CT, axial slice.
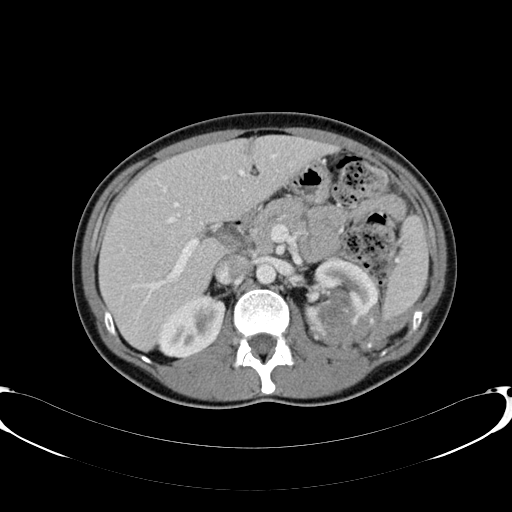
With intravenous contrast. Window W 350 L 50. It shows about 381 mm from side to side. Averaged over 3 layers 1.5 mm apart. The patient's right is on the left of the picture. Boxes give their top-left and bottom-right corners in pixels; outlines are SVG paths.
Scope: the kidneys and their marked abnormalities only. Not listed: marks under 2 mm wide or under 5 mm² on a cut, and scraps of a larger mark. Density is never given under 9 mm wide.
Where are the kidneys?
The right renal parenchyma is at x1=158 y1=296 x2=227 y2=360, at the level of its upper pole. Left kidney tissue: in two parts, outline M324 303L325 305L322 306L317 311V321L322 331L320 332L319 331L309 330V324L311 322L306 312L307 307L315 306Z and outline M326 259H336L351 263L360 268L372 281L378 299L376 306L373 307L368 317L363 316L358 321V324H351L354 316L355 309L347 293L345 291L336 290L332 292L330 295L317 283V270L321 263L324 262V260Z.
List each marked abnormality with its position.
- Abnormality of the left kidney, 7.5 x 4.9 cm, outline M335 290L346 291L350 296L355 308L354 317L351 322L352 324H358V320L362 316L367 317L373 306L378 305L380 306L381 315L389 320L405 314L411 315L399 331L392 334L386 339L388 340L382 349L375 348L370 350L369 352L359 351L360 348L355 343L352 344L349 348H338L331 346L318 339H315L311 330L320 332L322 330L317 322V310L330 300L329 296L331 295V292Z; average density 65 HU, hypodense to the adjacent parenchyma (125 HU).
No abnormality is recorded in the right kidney on this cut.